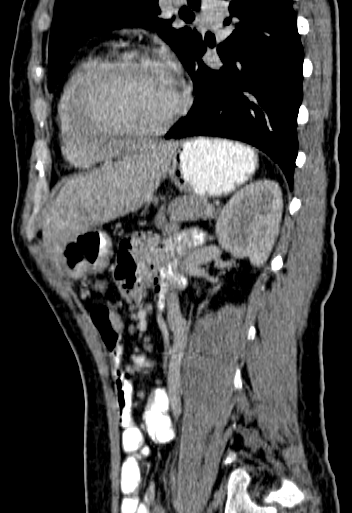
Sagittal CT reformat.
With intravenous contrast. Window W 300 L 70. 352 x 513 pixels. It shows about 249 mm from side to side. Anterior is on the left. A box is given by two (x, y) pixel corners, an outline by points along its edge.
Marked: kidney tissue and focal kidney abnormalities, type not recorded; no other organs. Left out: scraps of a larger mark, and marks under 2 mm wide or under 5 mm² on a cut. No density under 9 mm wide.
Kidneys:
Left kidney tissue: outline (257, 180) (275, 180) (280, 187) (283, 202) (279, 235) (277, 237) (277, 240) (270, 255) (261, 267) (254, 267) (251, 263) (249, 263) (245, 257) (240, 258) (230, 254) (221, 248) (216, 239) (216, 223) (226, 204) (240, 189) (244, 189) (247, 185).
No lesion is recorded in the left kidney on this cut.